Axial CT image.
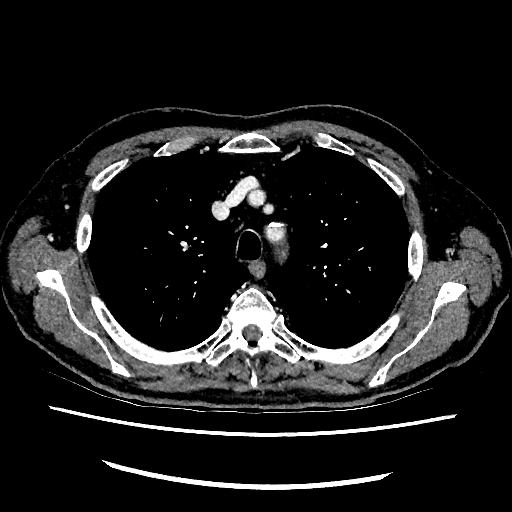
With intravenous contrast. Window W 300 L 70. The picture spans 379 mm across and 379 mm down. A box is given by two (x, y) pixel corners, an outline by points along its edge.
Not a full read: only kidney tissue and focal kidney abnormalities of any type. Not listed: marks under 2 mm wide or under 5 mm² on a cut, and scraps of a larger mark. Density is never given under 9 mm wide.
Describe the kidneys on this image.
No kidney is on this slice, which lies roughly 21 cm above the level of the kidneys.